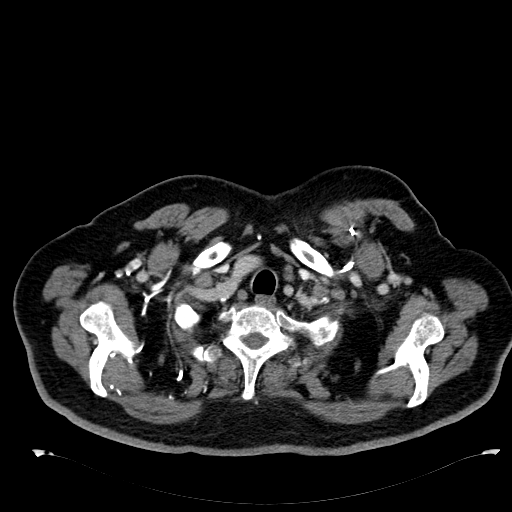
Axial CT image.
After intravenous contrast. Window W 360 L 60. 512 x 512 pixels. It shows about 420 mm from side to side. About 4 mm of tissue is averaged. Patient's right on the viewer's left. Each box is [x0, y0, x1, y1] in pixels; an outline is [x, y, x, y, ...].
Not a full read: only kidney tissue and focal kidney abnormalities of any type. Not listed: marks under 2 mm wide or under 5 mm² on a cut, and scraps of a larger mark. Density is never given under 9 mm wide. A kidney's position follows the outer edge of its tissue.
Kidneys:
No kidney is on this slice, which lies roughly 25 cm above the level of the kidneys.